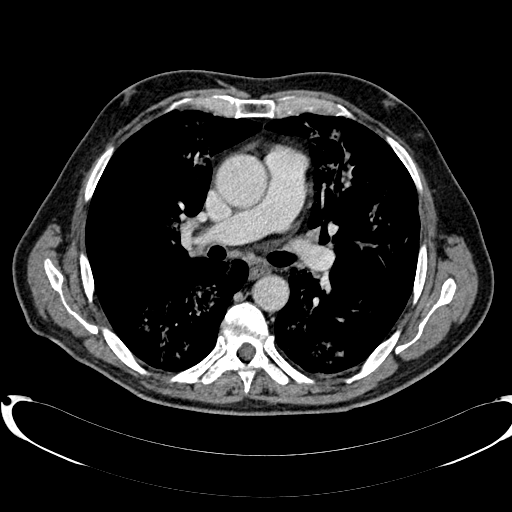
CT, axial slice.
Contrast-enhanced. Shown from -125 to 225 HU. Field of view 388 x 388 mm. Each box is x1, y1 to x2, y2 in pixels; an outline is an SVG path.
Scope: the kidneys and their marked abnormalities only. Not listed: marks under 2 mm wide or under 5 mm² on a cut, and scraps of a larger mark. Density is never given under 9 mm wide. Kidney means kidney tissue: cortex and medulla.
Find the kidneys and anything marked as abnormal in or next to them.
This slice is about 18 cm above the level of the kidneys and shows no kidney.